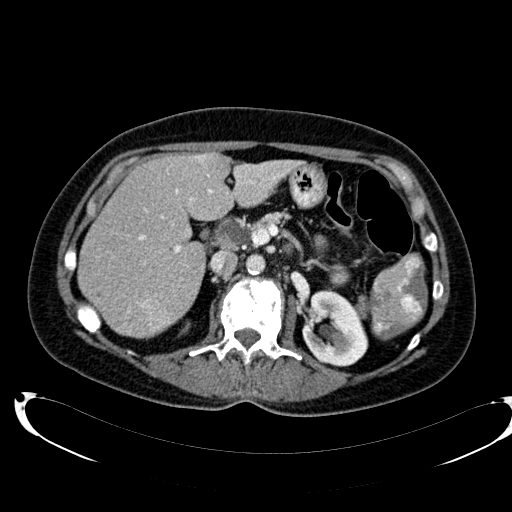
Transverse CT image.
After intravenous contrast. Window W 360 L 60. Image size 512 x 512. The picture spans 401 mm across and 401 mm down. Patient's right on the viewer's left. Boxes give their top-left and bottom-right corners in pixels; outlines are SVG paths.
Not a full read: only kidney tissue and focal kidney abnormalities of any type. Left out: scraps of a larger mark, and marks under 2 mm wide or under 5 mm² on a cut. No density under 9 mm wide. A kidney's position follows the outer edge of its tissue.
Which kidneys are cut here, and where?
The right kidney ends at about this level. Left kidney x1=301 y1=290 x2=368 y2=368.
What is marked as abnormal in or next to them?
The left kidney shows no marked abnormality here.